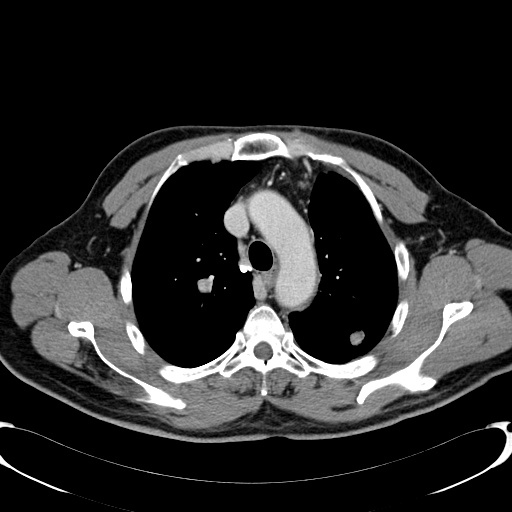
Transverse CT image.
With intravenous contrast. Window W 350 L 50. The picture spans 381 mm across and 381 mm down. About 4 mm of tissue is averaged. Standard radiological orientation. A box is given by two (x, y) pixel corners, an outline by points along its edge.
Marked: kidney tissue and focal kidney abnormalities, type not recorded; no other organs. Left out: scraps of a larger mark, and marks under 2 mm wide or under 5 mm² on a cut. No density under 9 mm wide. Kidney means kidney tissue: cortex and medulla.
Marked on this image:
The slice lies above the level of the kidneys, by roughly 22 cm; no kidney tissue is cut.